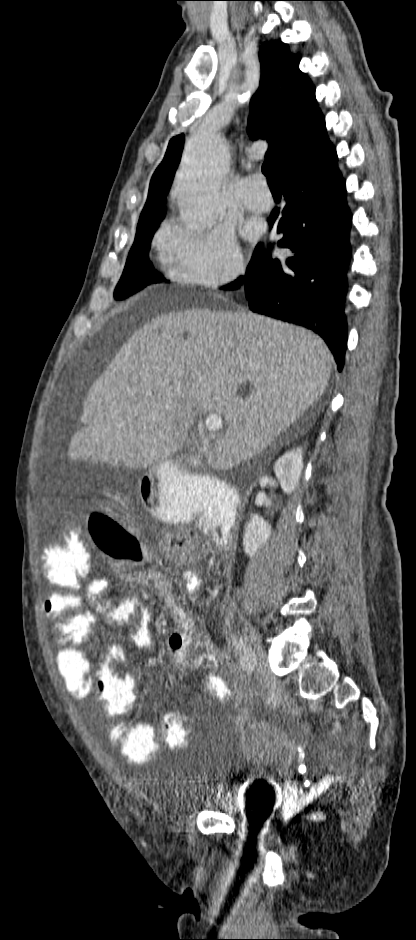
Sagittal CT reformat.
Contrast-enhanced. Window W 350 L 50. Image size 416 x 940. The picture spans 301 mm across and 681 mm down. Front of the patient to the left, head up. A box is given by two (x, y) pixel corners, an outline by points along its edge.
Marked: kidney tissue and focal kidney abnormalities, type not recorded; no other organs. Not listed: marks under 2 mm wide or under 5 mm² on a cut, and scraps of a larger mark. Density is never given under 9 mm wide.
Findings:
Right kidney tissue: in two parts, outline (253, 515) (262, 516) (269, 524) (270, 530) (269, 531) (269, 536) (266, 539) (265, 544) (252, 557) (245, 552) (244, 549) (244, 534) (245, 530) (247, 528) (247, 524) (250, 520) (251, 516) and outline (299, 447) (303, 449) (303, 457) (301, 476) (299, 478) (298, 486) (294, 491) (290, 493) (285, 493) (281, 488) (279, 480) (274, 473) (274, 466) (277, 460) (282, 457) (285, 453) (292, 449) (297, 449).
No focal abnormality is recorded in the right kidney on this cut.